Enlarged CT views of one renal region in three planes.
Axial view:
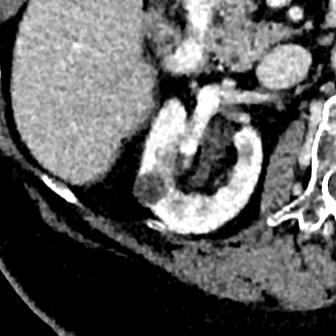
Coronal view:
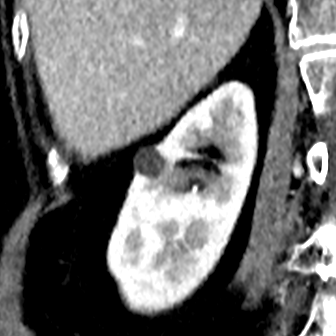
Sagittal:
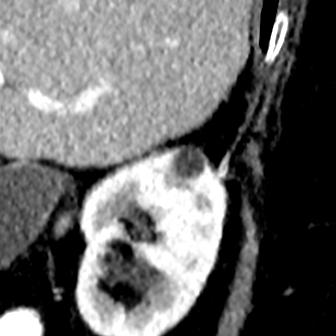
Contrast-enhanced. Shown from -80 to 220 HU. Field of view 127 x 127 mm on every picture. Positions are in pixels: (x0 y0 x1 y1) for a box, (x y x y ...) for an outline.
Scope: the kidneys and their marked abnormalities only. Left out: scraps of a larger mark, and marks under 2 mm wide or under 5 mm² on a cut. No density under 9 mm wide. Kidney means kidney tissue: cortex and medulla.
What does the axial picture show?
Right kidney tissue: outline (167 102 176 102 181 106 186 113 187 122 190 127 190 132 181 143 181 150 173 164 171 172 171 174 177 181 179 188 185 193 211 195 216 192 221 192 227 186 240 166 240 153 238 150 237 133 243 127 251 127 258 133 258 139 261 142 262 147 262 167 256 182 256 188 242 209 216 230 197 234 178 233 156 212 150 210 150 207 167 195 168 186 158 172 149 172 139 176 139 167 141 163 141 156 151 136 155 117).
The right kidney has a lesion of 14 x 13 mm, lateral part, at (133 170 170 209); attenuation near 15 HU, darker than the nearby kidney tissue (about 145 HU).
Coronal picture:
Right kidney tissue: outline (232 81 246 84 252 92 253 113 258 125 255 167 249 192 229 233 226 246 221 252 213 268 199 285 178 301 163 309 147 310 137 307 127 299 126 295 121 291 117 279 110 272 111 264 108 256 110 234 116 226 126 204 130 193 130 188 134 182 136 174 155 181 169 173 167 161 156 150 156 146 175 127 185 113 194 109 213 92).
- The right kidney has a lesion of 15 x 12 mm, lateral part, at (132 143 171 183).
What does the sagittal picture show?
Right kidney tissue: outline (173 149 179 151 172 162 174 175 176 177 183 181 193 179 203 171 206 165 210 165 214 172 215 179 227 197 227 212 223 220 221 236 215 258 204 279 199 293 188 310 160 335 101 335 82 315 76 295 77 280 83 260 87 253 88 246 87 238 82 228 82 217 86 212 87 200 90 194 107 180 116 169 138 163 153 154 163 153).
14 x 13 mm lesion of the right kidney, posterior part, at (169 143 209 183).
The lesion at (133 170 170 209) (axial), (132 143 171 183) (coronal) and (169 143 209 183) (sagittal) is one and the same: right kidney, lateral part, at the junction of the middle third and upper third, 13 mm wide, 14 mm deep and 14 mm tall on these cuts.